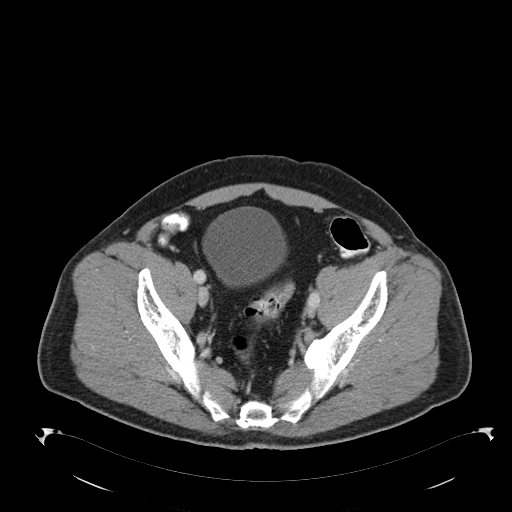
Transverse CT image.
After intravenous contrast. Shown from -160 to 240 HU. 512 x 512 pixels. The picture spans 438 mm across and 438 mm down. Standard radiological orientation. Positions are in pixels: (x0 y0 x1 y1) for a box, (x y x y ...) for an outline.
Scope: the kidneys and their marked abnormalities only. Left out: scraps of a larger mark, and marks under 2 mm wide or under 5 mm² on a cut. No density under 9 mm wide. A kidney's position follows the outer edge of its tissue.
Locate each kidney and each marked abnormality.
The slice lies below the level of the kidneys, by about 10 cm; no kidney tissue is cut.